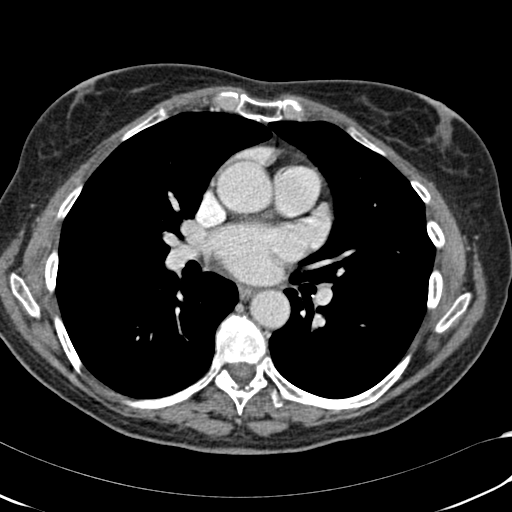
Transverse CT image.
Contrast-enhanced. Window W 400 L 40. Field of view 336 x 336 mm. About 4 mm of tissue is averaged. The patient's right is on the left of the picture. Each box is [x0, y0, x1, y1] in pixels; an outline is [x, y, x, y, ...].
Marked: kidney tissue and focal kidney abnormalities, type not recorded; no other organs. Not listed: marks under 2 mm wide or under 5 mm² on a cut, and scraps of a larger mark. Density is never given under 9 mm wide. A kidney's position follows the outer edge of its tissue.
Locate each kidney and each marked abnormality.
This slice is about 13 cm above the level of the kidneys and shows no kidney.